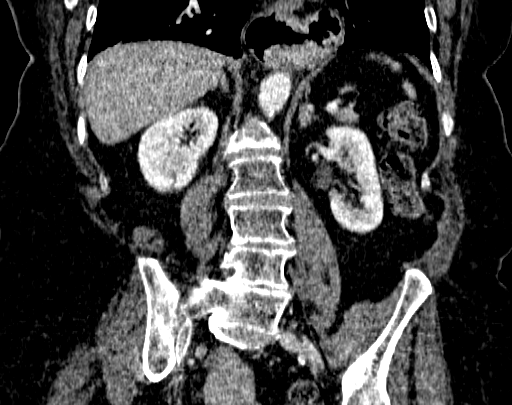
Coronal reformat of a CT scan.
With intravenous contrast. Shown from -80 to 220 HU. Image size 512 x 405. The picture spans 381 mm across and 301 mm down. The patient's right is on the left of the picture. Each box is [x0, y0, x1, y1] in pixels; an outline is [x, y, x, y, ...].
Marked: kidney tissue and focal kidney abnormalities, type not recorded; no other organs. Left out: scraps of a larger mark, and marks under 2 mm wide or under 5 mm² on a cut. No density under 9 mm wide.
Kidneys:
Right kidney tissue: outline [193, 107, 205, 107, 207, 109, 212, 109, 211, 112, 214, 113, 217, 117, 218, 129, 215, 134, 214, 141, 210, 149, 196, 163, 194, 177, 188, 185, 181, 191, 157, 191, 149, 185, 141, 171, 140, 164, 138, 161, 139, 143, 142, 140, 146, 131, 157, 121, 161, 121, 165, 117, 170, 117, 176, 113, 182, 113, 187, 109, 191, 109]. Left kidney tissue: outline [337, 127, 351, 127, 352, 129, 356, 129, 362, 133, 367, 138, 372, 149, 372, 152, 374, 154, 375, 168, 378, 174, 380, 194, 382, 196, 383, 216, 379, 226, 371, 232, 367, 232, 365, 234, 350, 232, 346, 228, 344, 228, 336, 220, 332, 212, 330, 192, 333, 191, 340, 192, 347, 200, 347, 202, 351, 204, 354, 208, 361, 208, 363, 206, 363, 203, 360, 198, 360, 188, 357, 183, 356, 177, 351, 173, 347, 173, 343, 169, 341, 169, 337, 163, 337, 154, 334, 149, 334, 146, 329, 142, 329, 132, 332, 129, 336, 129].
No lesion is recorded in either kidney on this cut.